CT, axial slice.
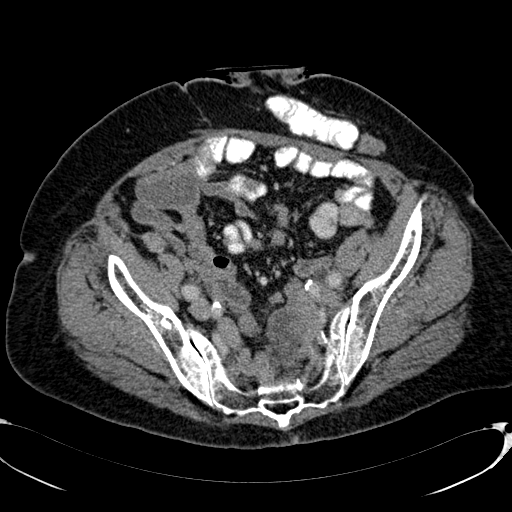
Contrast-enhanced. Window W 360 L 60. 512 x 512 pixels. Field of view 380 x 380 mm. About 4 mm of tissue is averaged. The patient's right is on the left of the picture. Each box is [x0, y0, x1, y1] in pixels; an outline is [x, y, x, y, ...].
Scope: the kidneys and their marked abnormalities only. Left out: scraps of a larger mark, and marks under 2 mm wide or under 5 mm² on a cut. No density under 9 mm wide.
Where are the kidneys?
This slice is about 6 cm below the level of the kidneys and shows no kidney.
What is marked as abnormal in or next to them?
None.